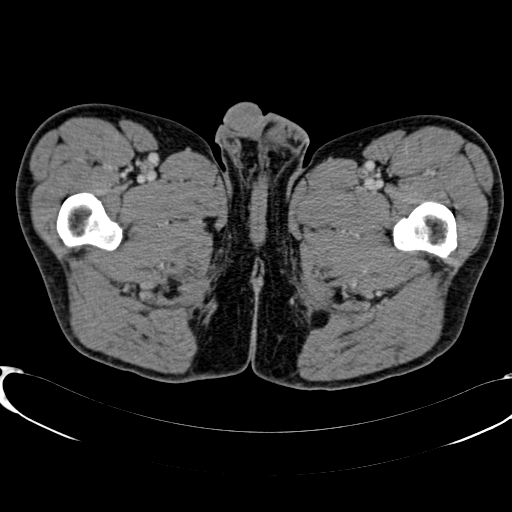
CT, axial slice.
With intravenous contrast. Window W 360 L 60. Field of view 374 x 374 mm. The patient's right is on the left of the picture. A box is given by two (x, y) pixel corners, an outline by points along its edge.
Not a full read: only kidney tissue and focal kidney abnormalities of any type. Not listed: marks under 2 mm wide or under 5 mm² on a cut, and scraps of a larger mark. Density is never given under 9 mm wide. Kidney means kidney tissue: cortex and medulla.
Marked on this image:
This slice is about 27 cm below the level of the kidneys and shows no kidney.